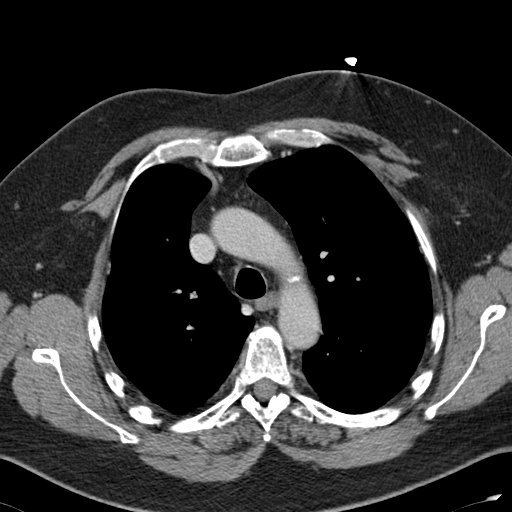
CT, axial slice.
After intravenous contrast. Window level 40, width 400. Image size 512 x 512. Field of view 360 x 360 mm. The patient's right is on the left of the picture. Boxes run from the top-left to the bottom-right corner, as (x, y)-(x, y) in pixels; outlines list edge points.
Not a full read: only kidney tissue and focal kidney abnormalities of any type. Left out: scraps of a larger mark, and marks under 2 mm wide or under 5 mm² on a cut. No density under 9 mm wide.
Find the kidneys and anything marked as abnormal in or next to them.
No kidney is on this slice, which lies about 19 cm above the level of the kidneys.